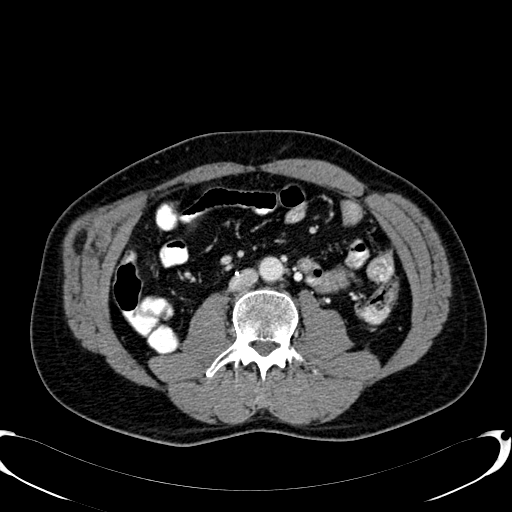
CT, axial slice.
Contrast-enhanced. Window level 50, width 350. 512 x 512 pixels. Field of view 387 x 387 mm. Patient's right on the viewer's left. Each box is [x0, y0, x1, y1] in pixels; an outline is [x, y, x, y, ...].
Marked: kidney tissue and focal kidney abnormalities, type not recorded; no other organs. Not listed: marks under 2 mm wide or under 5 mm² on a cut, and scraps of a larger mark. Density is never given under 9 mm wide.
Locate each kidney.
The slice lies below the level of the kidney, by less than 3 cm; no kidney tissue is cut.
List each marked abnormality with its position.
None.